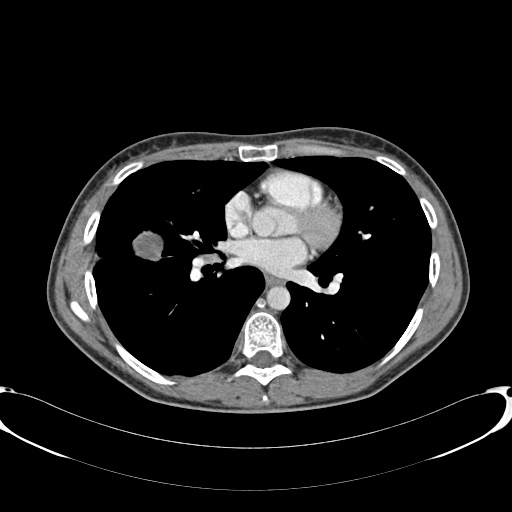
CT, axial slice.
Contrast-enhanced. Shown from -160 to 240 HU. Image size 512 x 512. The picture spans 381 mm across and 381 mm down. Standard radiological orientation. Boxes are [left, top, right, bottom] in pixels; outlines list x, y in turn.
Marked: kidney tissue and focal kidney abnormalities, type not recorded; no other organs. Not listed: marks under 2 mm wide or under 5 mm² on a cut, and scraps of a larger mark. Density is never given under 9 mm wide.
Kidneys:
The slice lies above the level of the kidneys, by roughly 11 cm; no kidney tissue is cut.